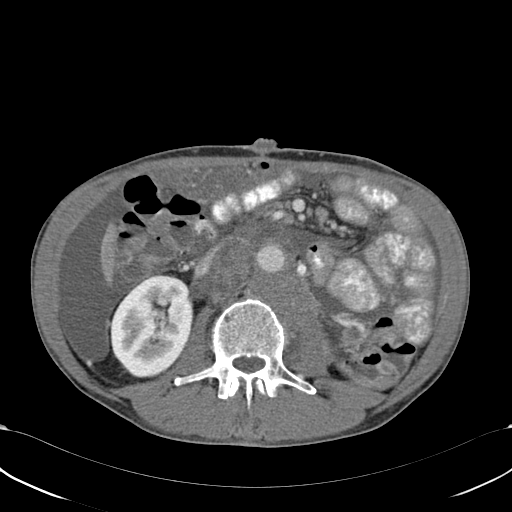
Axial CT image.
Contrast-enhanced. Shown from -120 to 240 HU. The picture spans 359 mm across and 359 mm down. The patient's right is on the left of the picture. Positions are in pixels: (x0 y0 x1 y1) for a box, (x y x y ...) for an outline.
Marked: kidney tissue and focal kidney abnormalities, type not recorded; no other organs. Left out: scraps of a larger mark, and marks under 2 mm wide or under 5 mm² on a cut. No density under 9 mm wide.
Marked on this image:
Right kidney (109 275 195 380). The left kidney is absent.
No abnormality is recorded in the right kidney on this cut.